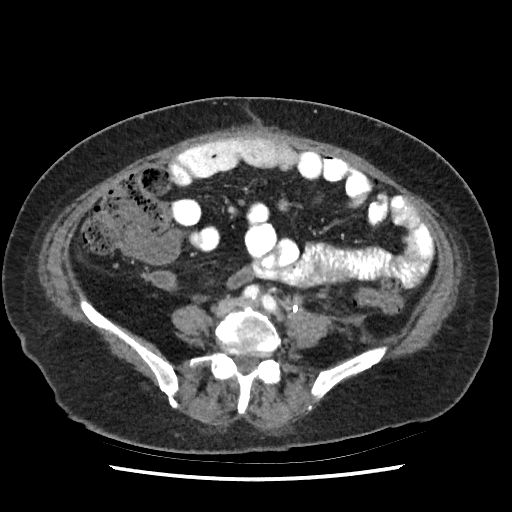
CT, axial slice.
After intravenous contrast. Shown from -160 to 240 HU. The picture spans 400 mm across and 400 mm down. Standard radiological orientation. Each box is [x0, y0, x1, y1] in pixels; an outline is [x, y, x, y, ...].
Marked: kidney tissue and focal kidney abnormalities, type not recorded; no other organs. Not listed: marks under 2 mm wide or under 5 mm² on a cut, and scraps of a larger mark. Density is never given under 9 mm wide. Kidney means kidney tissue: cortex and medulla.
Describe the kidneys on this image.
The slice lies below the level of the kidneys, by less than 3 cm; no kidney tissue is cut.